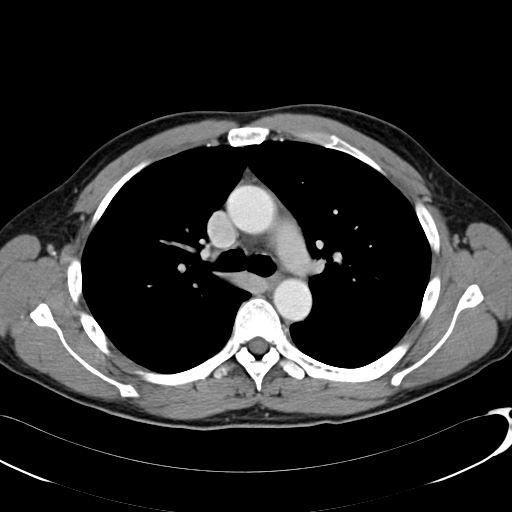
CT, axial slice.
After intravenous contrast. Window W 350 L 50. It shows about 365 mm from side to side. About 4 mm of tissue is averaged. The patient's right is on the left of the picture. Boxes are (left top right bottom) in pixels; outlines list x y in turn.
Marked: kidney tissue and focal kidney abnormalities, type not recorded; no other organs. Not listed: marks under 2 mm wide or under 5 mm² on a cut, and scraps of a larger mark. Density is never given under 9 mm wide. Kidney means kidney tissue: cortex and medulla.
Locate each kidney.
This slice is about 18 cm above the level of the kidneys and shows no kidney.
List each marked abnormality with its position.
None.